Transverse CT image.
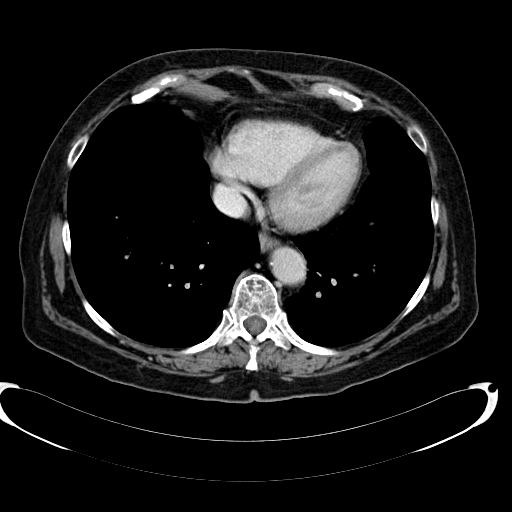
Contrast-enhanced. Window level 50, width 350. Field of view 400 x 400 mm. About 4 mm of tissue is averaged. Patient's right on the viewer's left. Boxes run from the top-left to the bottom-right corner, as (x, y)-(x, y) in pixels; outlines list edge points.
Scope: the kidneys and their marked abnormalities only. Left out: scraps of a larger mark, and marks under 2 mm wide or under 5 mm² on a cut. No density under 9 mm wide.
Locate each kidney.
This slice is roughly 8 cm above the level of the kidneys and shows no kidney.
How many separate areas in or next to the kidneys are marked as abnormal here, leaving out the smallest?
None.